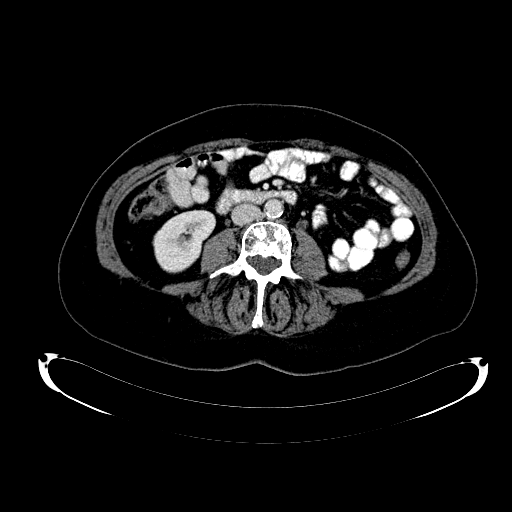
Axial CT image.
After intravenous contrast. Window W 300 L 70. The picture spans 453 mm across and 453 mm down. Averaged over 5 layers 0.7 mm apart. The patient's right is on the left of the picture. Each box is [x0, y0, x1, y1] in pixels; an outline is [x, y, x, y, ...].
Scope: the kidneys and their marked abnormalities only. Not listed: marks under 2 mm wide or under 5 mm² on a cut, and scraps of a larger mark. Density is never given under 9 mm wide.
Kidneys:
Right kidney tissue: [152, 208, 218, 274], at the level of its lower pole. The left kidney is not seen on this cut.
The right kidney shows no marked lesion here.